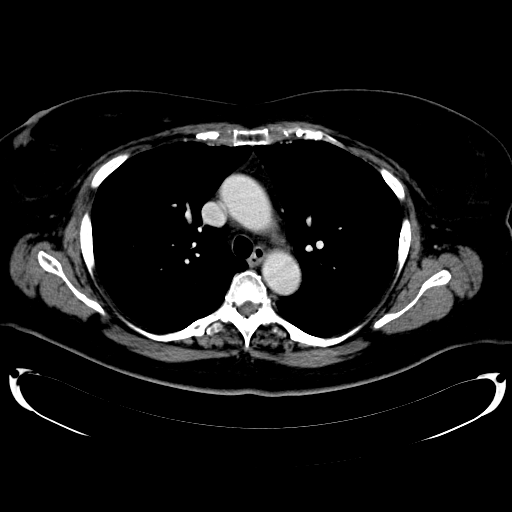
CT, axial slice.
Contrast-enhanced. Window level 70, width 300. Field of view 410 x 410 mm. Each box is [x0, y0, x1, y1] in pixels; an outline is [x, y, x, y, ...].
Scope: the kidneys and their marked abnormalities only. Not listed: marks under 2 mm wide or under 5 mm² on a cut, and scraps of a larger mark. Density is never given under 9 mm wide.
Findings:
This slice is about 23 cm above the level of the kidney and shows no kidney.